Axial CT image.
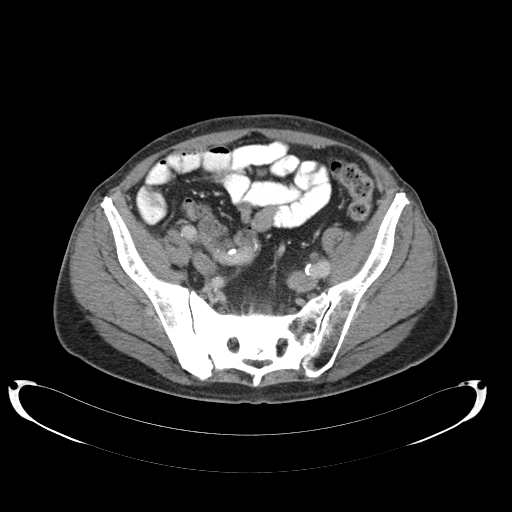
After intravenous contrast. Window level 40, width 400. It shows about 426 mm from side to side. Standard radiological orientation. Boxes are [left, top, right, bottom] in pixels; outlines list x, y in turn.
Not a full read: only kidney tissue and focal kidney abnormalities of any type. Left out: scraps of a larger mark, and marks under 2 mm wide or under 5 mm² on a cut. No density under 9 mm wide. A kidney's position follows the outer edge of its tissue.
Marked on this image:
No kidney is on this slice, which lies about 8 cm below the level of the kidneys.